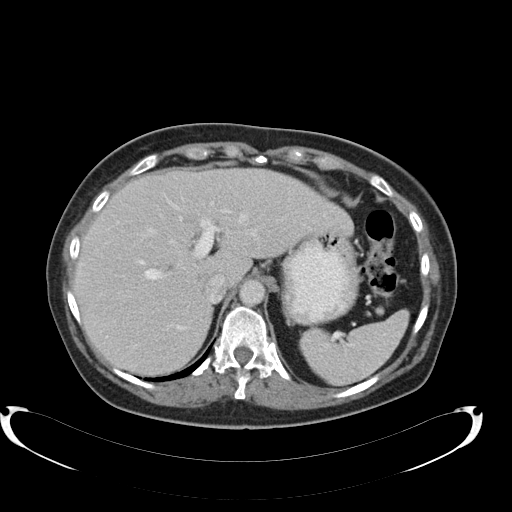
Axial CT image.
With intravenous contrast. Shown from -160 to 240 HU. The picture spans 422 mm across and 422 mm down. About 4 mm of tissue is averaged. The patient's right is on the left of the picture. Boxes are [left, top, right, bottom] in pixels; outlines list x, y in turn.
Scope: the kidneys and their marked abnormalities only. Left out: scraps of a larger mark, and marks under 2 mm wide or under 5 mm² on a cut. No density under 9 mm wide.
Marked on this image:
No kidney is on this slice, which lies less than 3 cm above the level of the kidneys.